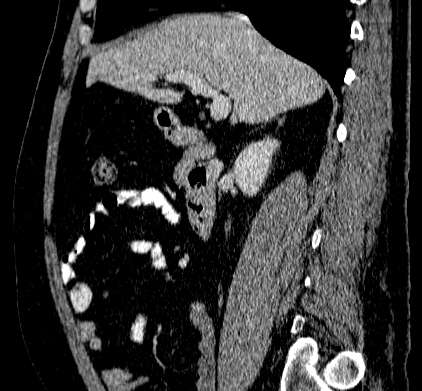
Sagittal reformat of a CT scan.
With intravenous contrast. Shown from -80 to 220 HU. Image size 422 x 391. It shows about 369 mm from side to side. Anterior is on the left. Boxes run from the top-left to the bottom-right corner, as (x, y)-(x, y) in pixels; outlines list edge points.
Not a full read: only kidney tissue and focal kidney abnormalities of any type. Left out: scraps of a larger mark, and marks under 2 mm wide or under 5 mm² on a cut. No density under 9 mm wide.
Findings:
Right kidney tissue: outline (263, 139) (273, 139) (277, 142) (278, 146) (271, 157) (267, 175) (260, 189) (252, 195) (247, 194) (241, 190) (237, 184) (233, 175) (232, 165) (237, 162) (239, 154) (247, 146) (254, 142) (260, 142).
The right kidney shows no marked focal lesion here.